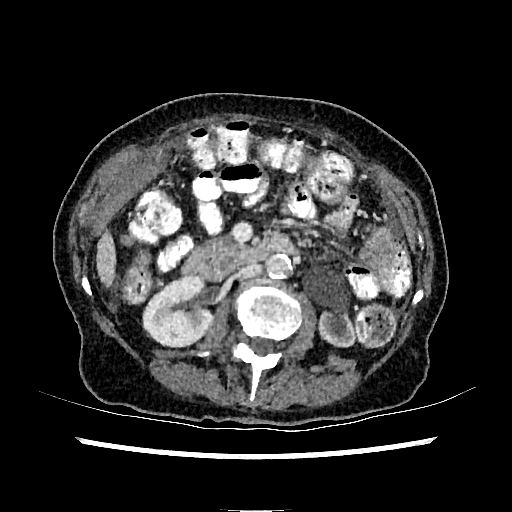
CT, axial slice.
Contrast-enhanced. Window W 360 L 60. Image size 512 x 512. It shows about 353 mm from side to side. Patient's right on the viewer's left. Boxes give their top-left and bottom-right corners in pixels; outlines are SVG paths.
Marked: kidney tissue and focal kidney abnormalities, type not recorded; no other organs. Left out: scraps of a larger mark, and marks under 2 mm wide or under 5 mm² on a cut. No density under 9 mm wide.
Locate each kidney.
Right kidney tissue: x1=141 y1=275 x2=214 y2=349, at the level of its middle third. The left renal parenchyma is at x1=318 y1=311 x2=357 y2=349; the slice crosses its lower third.
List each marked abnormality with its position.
No focal abnormality is marked in either kidney on this image.